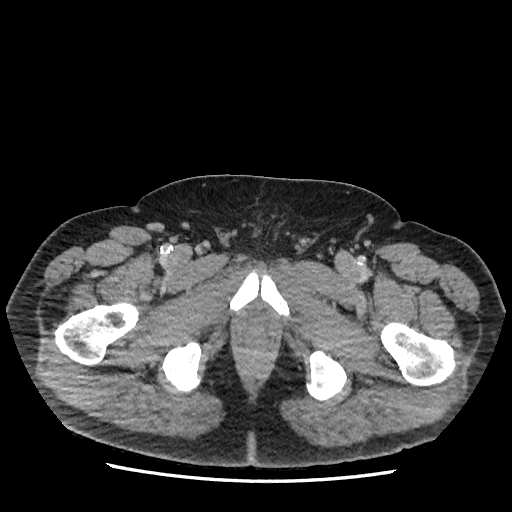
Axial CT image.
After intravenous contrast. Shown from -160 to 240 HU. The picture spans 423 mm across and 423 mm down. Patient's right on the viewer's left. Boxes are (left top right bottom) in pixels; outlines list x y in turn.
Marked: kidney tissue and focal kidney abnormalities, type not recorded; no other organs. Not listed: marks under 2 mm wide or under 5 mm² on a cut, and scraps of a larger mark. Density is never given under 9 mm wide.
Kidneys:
This slice is about 18 cm below the level of the kidneys and shows no kidney.